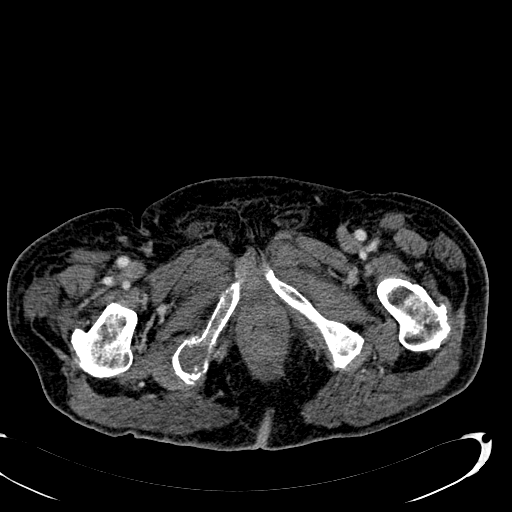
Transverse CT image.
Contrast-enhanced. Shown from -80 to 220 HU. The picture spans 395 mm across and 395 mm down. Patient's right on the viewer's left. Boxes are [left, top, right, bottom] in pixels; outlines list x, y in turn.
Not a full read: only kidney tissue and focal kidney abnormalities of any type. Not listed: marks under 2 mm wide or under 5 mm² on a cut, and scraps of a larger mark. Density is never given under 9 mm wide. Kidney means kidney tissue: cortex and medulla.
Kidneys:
No kidney is on this slice, which lies roughly 17 cm below the level of the kidneys.